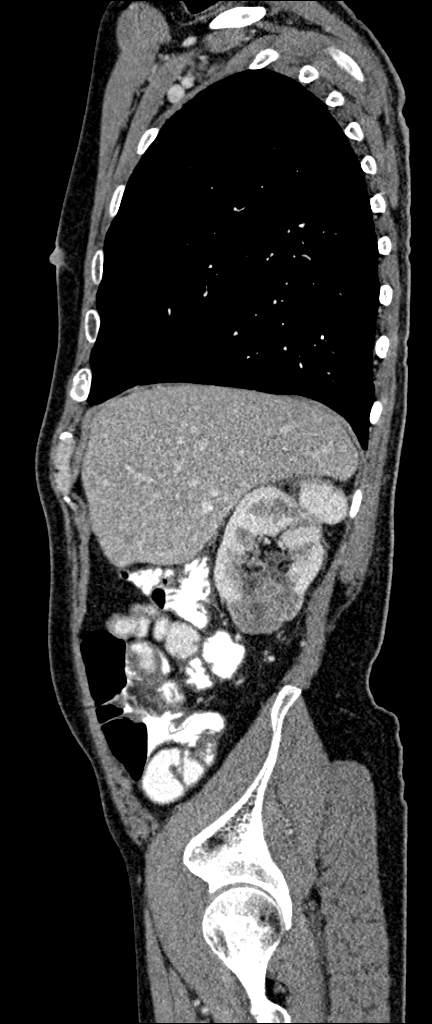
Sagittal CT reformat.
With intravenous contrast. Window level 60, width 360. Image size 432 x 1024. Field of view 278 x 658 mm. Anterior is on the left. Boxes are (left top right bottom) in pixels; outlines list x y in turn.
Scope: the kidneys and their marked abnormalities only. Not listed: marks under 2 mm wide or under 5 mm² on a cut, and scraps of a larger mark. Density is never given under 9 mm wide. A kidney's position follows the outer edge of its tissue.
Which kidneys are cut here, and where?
Right kidney tissue: outline (305 484 330 485 336 488 343 494 347 500 347 510 344 514 343 519 339 523 324 525 318 531 324 548 324 557 318 572 314 576 312 582 303 596 302 603 299 603 299 596 292 588 296 585 299 579 296 577 287 576 292 568 293 561 289 556 285 543 285 533 282 529 279 528 268 531 258 539 258 558 254 561 247 563 243 567 242 571 246 577 249 577 251 575 276 575 283 576 285 578 283 581 267 580 262 588 252 589 249 587 242 587 239 589 239 592 244 597 231 603 230 607 227 607 218 589 214 584 214 569 216 557 224 537 226 527 231 521 238 504 246 495 263 487 273 487 280 491 297 497 302 491 302 487).
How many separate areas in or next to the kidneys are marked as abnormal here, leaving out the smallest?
One.
The right kidney has a focal abnormality of 51 x 36 mm, outline (286 576 299 578 296 586 292 589 299 595 299 602 301 604 300 611 294 616 286 619 278 630 270 633 248 634 236 627 230 614 229 607 230 603 243 597 244 596 239 593 239 588 260 588 265 583 265 580 282 581); about 60 HU inside, lower than the kidney tissue beside it (about 125 HU).